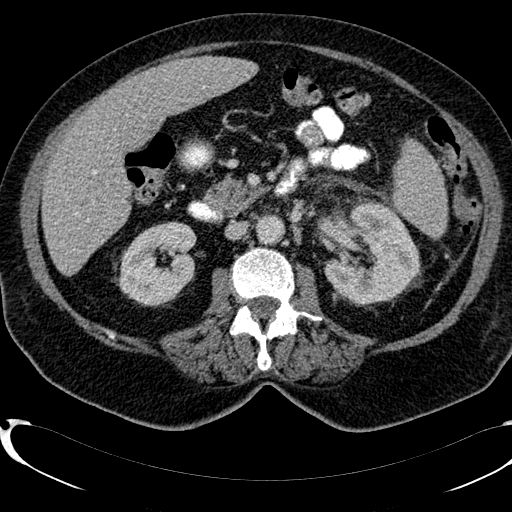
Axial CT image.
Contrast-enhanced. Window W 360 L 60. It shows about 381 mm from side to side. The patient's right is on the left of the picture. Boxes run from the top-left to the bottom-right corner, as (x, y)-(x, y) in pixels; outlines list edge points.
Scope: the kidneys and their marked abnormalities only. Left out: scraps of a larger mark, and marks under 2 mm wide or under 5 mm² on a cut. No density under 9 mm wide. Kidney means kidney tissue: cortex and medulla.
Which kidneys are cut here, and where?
The right renal parenchyma is at (118, 221)-(198, 307). Left kidney tissue: (323, 202)-(421, 307).
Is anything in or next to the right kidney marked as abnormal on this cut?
No. No abnormality is recorded in the right kidney on this cut.
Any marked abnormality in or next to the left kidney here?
None to list on this cut.